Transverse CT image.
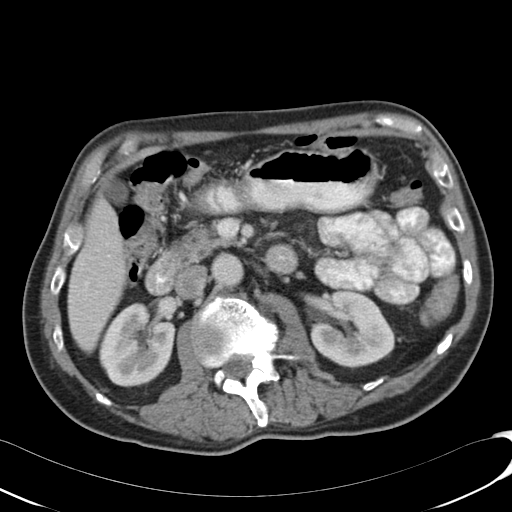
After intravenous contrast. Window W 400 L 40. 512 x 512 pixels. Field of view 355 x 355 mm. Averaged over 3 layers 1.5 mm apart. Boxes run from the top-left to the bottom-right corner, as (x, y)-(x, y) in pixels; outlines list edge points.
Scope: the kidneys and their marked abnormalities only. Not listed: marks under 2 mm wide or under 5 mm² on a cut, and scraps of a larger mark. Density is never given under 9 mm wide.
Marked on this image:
Right kidney tissue: outline (138, 303) (145, 304) (147, 307) (148, 322) (138, 330) (133, 338) (137, 349) (141, 353) (144, 354) (154, 335) (154, 330) (160, 323) (166, 323) (170, 324) (174, 330) (172, 351) (167, 362) (154, 379) (132, 385) (118, 385) (118, 383) (112, 380) (111, 376) (107, 372) (102, 363) (102, 344) (115, 319) (126, 308), cut through its mid portion. Left kidney tissue: outline (336, 293) (353, 293) (360, 296) (364, 296) (373, 302) (381, 310) (387, 325) (392, 331) (392, 333) (394, 333) (395, 338) (394, 347) (386, 355) (376, 360) (365, 363) (363, 365) (344, 366) (341, 363) (329, 358) (315, 345) (311, 334) (316, 325) (326, 324) (344, 335) (349, 335) (353, 333) (356, 329) (355, 324) (349, 317) (349, 315) (344, 311) (338, 311) (334, 308) (332, 296), at the level of its mid portion.
No focal abnormality is marked in either kidney on this image.